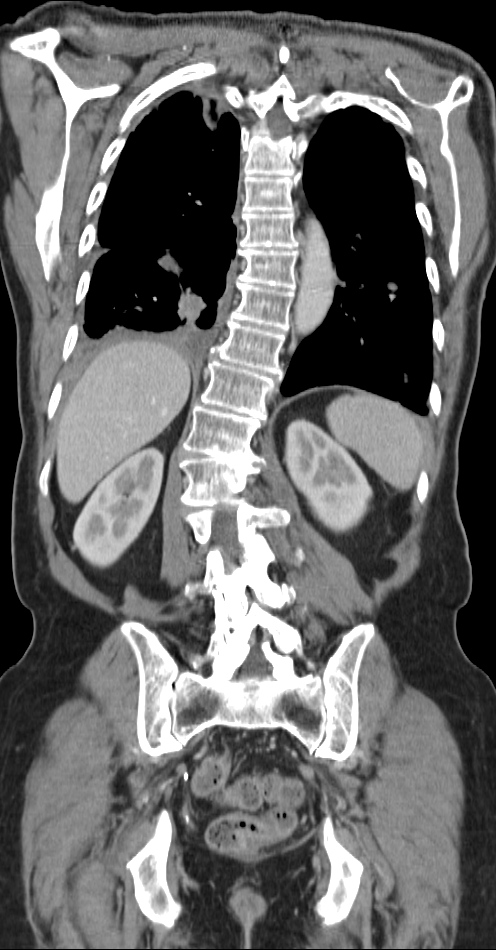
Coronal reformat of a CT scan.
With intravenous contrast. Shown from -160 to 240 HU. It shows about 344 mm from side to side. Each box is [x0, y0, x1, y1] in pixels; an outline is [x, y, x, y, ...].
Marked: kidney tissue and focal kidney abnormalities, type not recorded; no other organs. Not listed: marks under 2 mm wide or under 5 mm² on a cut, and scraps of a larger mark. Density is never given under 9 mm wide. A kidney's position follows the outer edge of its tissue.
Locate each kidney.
The right renal parenchyma is at [71, 446, 166, 566]. Left kidney tissue: [283, 418, 374, 532].
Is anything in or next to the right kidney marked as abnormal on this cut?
No. The right kidney shows no marked lesion here.
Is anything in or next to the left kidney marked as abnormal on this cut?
No. No lesion is recorded in the left kidney on this cut.